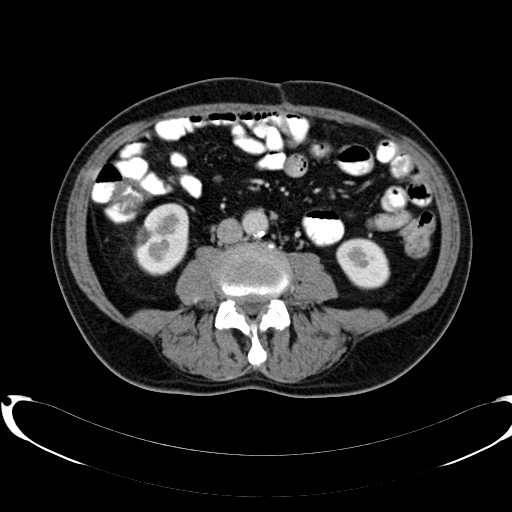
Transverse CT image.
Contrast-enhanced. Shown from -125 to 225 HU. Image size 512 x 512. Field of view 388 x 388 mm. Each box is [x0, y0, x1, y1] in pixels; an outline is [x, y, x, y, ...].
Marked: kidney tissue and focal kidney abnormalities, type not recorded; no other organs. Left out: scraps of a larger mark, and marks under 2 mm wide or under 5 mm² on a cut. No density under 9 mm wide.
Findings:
Right kidney tissue: outline [168, 203, 178, 204, 185, 208, 187, 215, 189, 216, 189, 234, 187, 235, 187, 248, 185, 255, 182, 257, 182, 259, 179, 261, 179, 263, 172, 271, 156, 276, 155, 274, 144, 271, 140, 267, 139, 262, 137, 261, 135, 249, 136, 244, 143, 245, 150, 237, 150, 233, 143, 228, 143, 224, 150, 212, 154, 208], at the level of its lower third. The left renal parenchyma is at [334, 236, 391, 291]; the slice crosses its lower third.
The right kidney has a focal lesion of 13 x 10 mm, lateral part, at [136, 227, 152, 246]; average density 25 HU, darker than the nearby kidney tissue (about 145 HU).